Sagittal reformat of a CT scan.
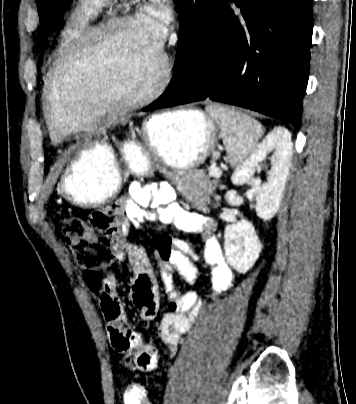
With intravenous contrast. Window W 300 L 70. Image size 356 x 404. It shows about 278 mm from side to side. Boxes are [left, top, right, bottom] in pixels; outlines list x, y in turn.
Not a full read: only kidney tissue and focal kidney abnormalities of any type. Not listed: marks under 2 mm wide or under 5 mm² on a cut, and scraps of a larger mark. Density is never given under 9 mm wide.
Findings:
Left kidney tissue: in two parts, outline [237, 221, 249, 222, 252, 225, 255, 231, 255, 235, 259, 241, 258, 255, 247, 271, 240, 271, 236, 269, 226, 256, 226, 227, 233, 222] and outline [277, 126, 281, 126, 290, 132, 293, 157, 291, 160, 291, 166, 286, 181, 284, 183, 283, 194, 279, 200, 276, 213, 274, 214, 269, 223, 266, 220, 262, 220, 257, 213, 258, 193, 263, 184, 267, 180, 268, 172, 272, 169, 274, 165, 273, 156, 267, 155, 263, 160, 261, 168, 255, 168, 253, 170, 255, 174, 247, 183, 234, 184, 231, 181, 231, 177, 234, 172, 238, 169, 240, 164, 256, 152, 259, 145, 267, 138, 271, 130].
The left kidney shows no marked focal abnormality here.